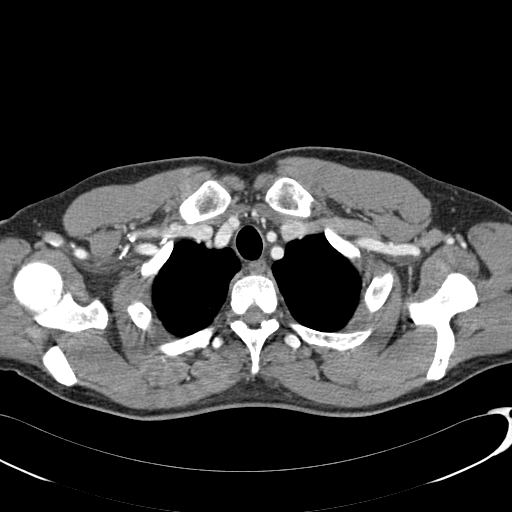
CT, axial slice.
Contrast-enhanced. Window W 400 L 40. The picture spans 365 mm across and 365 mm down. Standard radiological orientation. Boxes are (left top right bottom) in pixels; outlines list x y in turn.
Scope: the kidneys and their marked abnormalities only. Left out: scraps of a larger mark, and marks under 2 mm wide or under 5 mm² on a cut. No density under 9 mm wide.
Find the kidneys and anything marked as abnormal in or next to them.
This slice is roughly 26 cm above the level of the kidneys and shows no kidney.